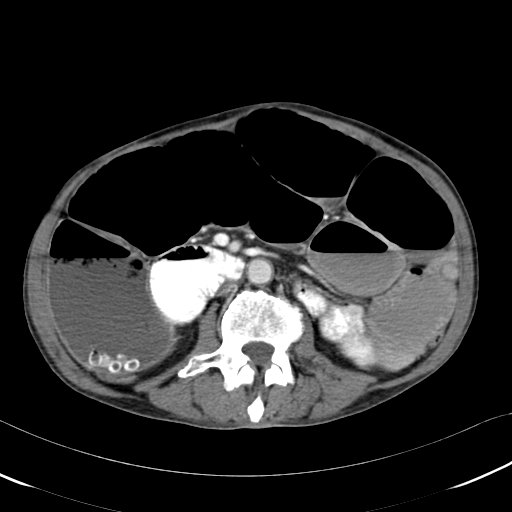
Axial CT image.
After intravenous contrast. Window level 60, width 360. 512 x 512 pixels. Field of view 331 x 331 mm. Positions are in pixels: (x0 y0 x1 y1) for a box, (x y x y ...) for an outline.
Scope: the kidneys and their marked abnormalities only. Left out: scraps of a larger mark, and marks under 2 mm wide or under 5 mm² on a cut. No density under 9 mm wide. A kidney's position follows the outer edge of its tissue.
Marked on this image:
No right kidney on this image. Left kidney tissue: outline (354 342 366 342 370 345 372 350 372 358 371 359 372 364 369 367 361 366 345 354 345 348 347 345 349 343), cut through its lower pole.
The left kidney shows no marked abnormality here.